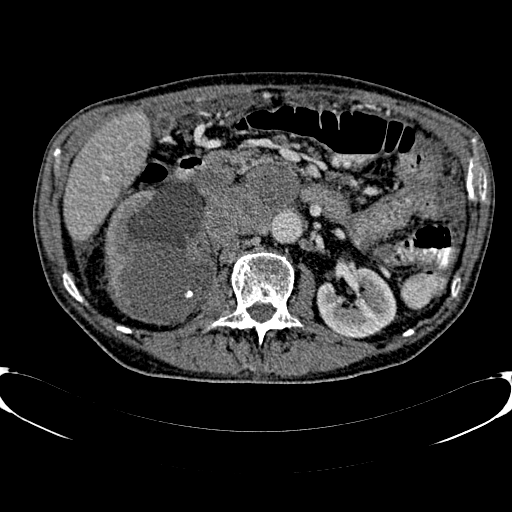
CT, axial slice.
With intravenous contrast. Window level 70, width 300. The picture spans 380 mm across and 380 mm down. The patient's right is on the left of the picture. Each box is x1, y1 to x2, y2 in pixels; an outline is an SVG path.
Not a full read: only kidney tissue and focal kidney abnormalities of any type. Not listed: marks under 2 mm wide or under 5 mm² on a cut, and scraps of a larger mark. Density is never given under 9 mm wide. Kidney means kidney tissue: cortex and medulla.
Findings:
Right kidney tissue: outline M139 191H154L155 193L151 203L141 212L136 214L129 222L128 240L130 247L126 252L121 265V285L123 295L132 313L136 317L135 319L125 311L120 304L113 299L111 295L110 275L105 255V245L107 240L106 229L108 228L110 218L116 211L117 207L125 198Z. The left renal parenchyma is at x1=316 y1=266 x2=399 y2=340.
- The right kidney has a lesion of 74 x 68 mm, outline M141 239L160 240L168 243H173L184 248H188L192 244L203 242L208 247L214 257L215 267L213 272V281L205 301L193 313L178 323L171 325H160L138 319L132 314L123 296L121 286V264L128 248L134 242Z; about 30 HU inside, with spots above 300 HU.
- Lesion of the left kidney, at x1=341 y1=253 x2=351 y2=264; seen only at its margin on this cut.